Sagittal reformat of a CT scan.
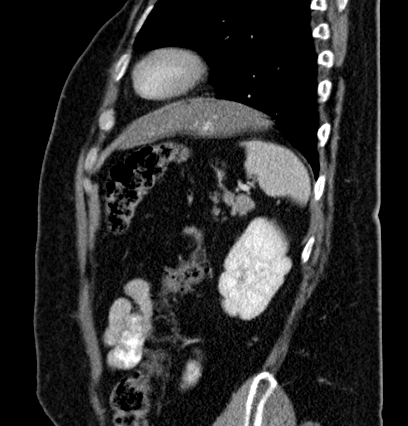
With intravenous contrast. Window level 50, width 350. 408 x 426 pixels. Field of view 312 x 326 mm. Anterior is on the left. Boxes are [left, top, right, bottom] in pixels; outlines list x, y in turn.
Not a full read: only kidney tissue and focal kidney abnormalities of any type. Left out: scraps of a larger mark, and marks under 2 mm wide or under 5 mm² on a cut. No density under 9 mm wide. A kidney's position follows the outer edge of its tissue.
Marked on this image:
Left kidney [217, 216, 293, 322].
No lesion is recorded in the left kidney on this cut.